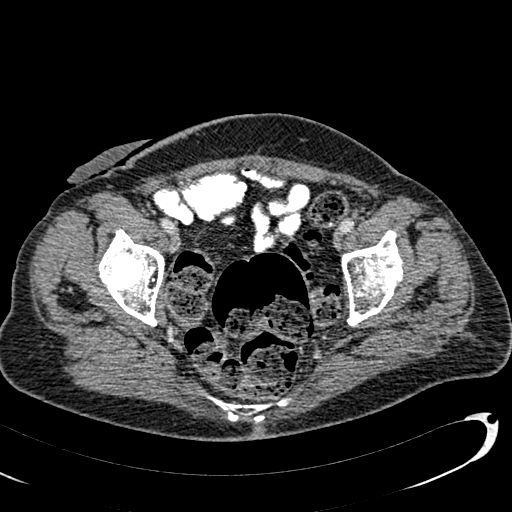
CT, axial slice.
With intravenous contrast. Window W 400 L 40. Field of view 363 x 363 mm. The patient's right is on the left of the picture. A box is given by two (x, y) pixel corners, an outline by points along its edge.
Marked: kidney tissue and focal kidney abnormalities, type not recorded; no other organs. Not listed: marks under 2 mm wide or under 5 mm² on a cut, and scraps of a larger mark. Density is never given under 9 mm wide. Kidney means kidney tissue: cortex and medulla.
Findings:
The slice lies below the level of the kidneys, by about 11 cm; no kidney tissue is cut.